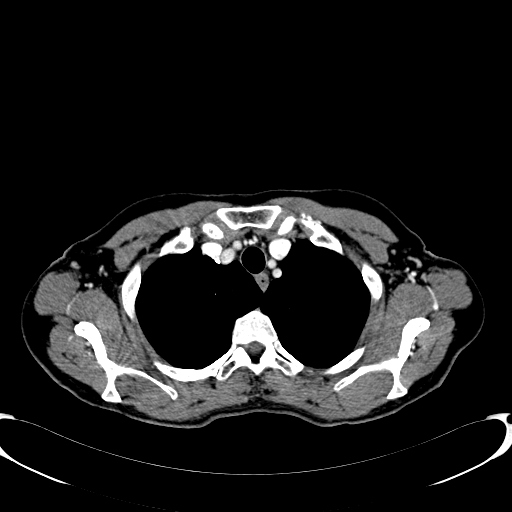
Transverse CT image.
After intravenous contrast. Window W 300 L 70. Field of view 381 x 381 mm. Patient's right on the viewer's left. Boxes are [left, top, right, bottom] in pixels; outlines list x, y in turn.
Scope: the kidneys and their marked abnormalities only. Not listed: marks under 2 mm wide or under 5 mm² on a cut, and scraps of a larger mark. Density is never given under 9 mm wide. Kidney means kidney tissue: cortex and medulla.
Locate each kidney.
No kidney is on this slice, which lies about 24 cm above the level of the kidneys.
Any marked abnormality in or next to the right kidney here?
No.
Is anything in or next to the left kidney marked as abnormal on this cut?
No.